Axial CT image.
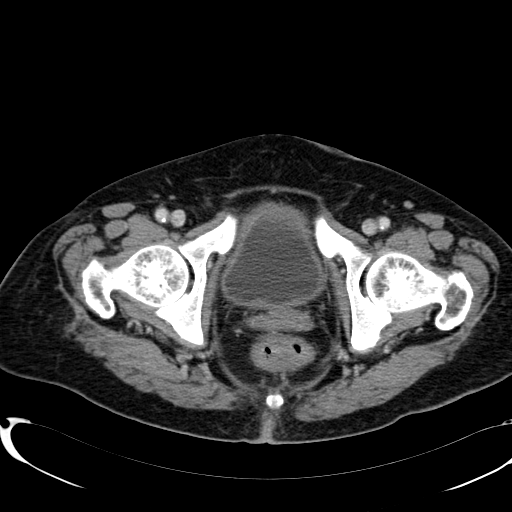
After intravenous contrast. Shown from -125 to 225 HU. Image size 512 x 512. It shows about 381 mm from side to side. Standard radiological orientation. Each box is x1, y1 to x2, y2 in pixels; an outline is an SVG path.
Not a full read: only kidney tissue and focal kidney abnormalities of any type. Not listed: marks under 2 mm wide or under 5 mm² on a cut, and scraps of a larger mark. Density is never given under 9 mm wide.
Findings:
No kidney is on this slice, which lies roughly 16 cm below the level of the kidneys.